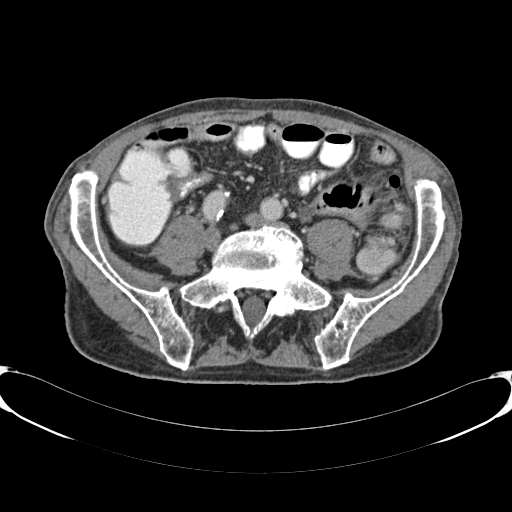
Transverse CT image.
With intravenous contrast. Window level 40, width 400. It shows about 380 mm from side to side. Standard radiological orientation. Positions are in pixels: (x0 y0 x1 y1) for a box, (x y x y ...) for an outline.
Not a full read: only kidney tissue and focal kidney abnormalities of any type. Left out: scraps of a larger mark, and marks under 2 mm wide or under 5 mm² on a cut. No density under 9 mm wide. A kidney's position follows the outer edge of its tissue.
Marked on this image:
The slice lies below the level of the kidneys, by roughly 8 cm; no kidney tissue is cut.